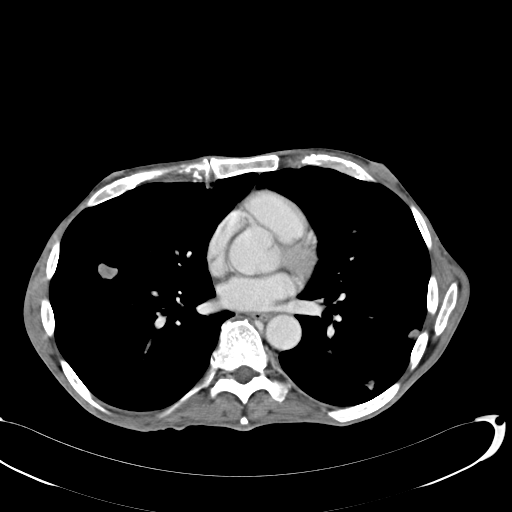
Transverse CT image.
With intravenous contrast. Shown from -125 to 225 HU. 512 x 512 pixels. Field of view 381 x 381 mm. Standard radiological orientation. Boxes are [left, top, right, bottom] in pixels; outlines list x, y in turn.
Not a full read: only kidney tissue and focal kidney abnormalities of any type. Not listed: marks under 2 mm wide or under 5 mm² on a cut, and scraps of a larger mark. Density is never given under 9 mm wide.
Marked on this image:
The slice lies above the level of the kidney, by roughly 17 cm; no kidney tissue is cut.